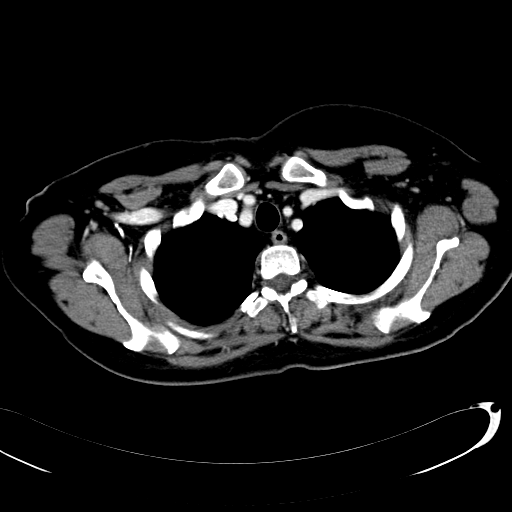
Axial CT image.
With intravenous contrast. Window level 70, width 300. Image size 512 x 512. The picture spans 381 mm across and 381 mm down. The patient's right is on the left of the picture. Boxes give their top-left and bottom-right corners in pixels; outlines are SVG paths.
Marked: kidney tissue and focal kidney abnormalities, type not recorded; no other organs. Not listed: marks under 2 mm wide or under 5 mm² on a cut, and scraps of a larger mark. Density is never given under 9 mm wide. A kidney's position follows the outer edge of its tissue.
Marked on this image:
The slice lies above the level of the kidneys, by roughly 24 cm; no kidney tissue is cut.